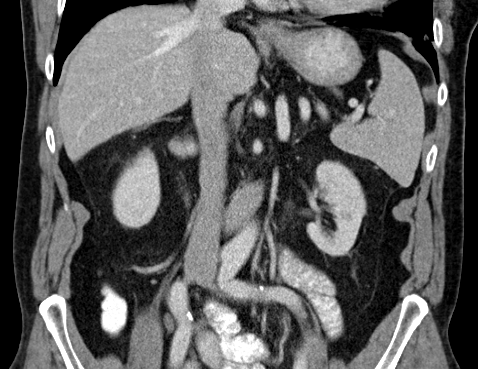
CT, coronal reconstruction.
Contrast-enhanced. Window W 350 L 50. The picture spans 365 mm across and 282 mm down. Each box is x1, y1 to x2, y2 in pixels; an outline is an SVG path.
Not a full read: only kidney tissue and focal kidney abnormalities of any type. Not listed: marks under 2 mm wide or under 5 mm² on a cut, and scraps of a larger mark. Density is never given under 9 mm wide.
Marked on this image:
Right kidney tissue: x1=111 y1=148 x2=162 y2=231. The left renal parenchyma is at x1=305 y1=159 x2=368 y2=258.
No abnormality is recorded in the right kidney on this cut.